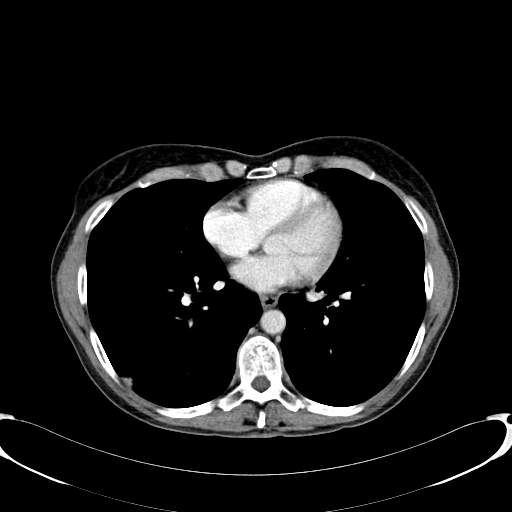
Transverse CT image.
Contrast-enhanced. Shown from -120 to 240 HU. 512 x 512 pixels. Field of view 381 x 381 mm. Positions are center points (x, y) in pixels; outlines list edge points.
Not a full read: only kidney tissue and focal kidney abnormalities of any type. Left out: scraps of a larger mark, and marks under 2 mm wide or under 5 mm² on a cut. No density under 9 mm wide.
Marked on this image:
The slice lies above the level of the kidneys, by about 10 cm; no kidney tissue is cut.